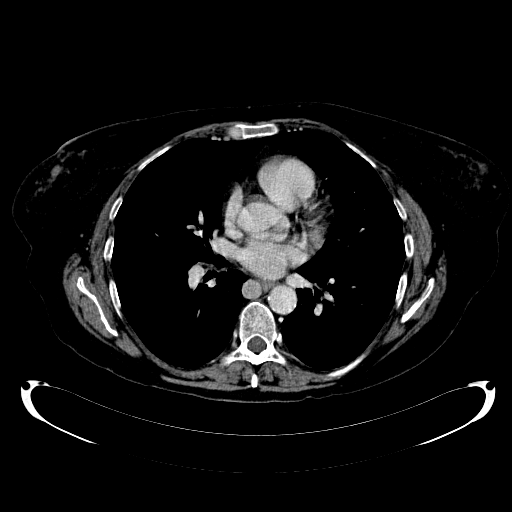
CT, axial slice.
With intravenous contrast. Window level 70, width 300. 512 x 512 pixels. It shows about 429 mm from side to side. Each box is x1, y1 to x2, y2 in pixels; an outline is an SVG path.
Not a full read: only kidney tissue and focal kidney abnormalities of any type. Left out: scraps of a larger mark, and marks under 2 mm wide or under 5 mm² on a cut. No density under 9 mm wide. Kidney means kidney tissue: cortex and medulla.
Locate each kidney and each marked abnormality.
No kidney is on this slice, which lies about 12 cm above the level of the kidney.